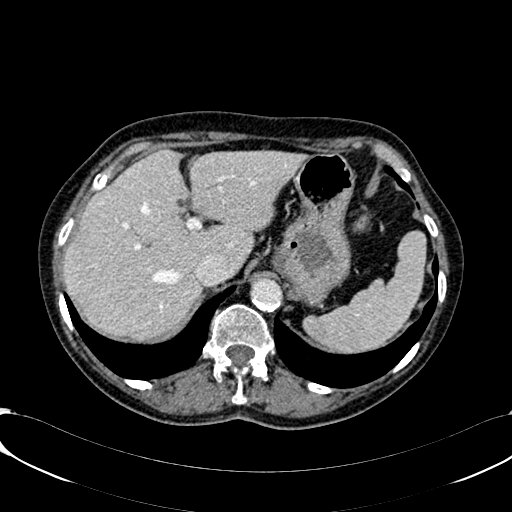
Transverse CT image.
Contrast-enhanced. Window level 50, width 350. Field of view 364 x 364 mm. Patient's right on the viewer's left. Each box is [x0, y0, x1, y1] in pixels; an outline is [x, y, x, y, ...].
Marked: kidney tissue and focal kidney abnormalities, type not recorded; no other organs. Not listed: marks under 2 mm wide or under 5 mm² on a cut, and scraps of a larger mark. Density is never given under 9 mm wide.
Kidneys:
No kidney is on this slice, which lies about 3 cm above the level of the kidneys.